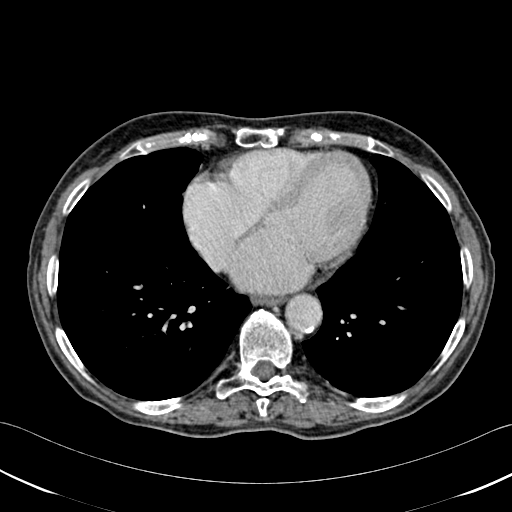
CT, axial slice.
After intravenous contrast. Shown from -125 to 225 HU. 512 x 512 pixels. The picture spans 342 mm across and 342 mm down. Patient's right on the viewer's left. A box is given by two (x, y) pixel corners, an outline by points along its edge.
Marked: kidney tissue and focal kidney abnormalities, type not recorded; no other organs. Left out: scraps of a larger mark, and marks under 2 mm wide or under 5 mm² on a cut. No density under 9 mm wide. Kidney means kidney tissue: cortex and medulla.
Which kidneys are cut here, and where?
The slice lies above the level of the kidneys, by roughly 9 cm; no kidney tissue is cut.
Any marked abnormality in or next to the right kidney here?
No.
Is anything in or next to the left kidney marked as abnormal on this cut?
No.